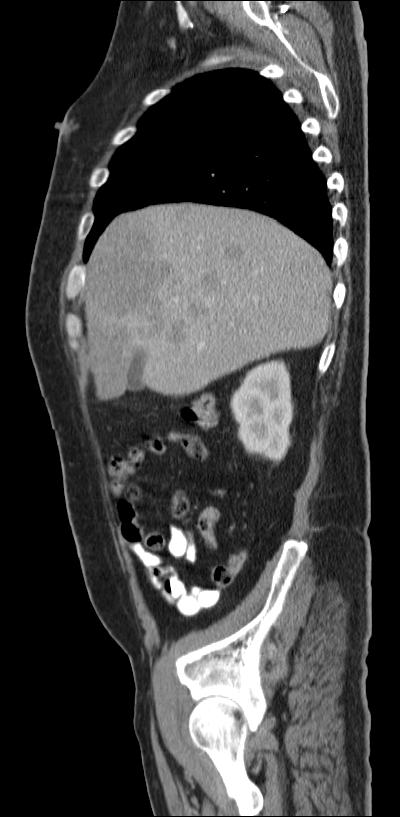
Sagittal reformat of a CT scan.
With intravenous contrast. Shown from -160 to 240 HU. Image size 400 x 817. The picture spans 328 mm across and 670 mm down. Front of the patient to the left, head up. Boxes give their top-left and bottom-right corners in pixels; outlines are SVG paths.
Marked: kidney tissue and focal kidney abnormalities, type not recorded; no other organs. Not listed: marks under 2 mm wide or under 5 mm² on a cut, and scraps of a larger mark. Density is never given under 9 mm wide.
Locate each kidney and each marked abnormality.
Right kidney tissue: outline M273 361H280L283 363L290 375L292 403V420L289 429L290 444L286 450L285 455L280 460H270L261 455L248 453L239 438V426L235 420L233 411L231 409V400L236 391L240 387L246 375L254 368Z.